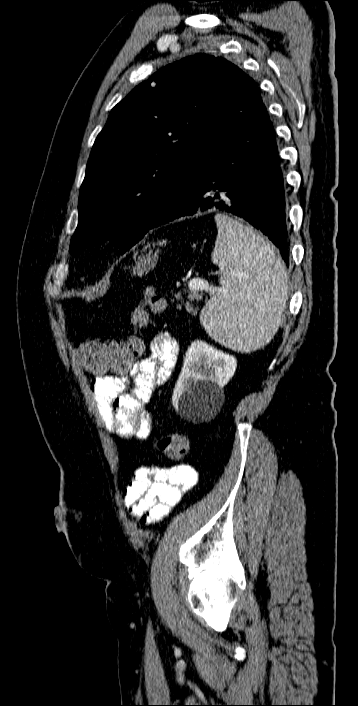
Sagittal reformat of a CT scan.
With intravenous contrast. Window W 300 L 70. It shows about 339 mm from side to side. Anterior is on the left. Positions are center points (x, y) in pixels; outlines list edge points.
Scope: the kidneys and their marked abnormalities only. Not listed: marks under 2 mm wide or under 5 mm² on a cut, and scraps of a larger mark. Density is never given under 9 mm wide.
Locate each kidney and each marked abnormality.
Left kidney tissue: outline (196, 340) (202, 340) (212, 345) (218, 350) (223, 350) (225, 353) (229, 353) (233, 356) (236, 360) (235, 374) (227, 384) (225, 391) (211, 380) (195, 380) (191, 382) (184, 388) (183, 393) (174, 406) (172, 401) (172, 394) (177, 379) (183, 368) (185, 353) (190, 344).
| Finding | Site and notes | Size | Density | Location |
|---|---|---|---|---|
| focal lesion, left kidney | lower third | 48 mm | mean about 5 HU, lower than the kidney tissue beside it (about 110 HU) | outline (193, 380) (213, 380) (215, 383) (219, 385) (220, 388) (222, 388) (223, 393) (225, 395) (220, 412) (208, 423) (191, 423) (186, 421) (177, 414) (176, 404) (178, 399) (183, 392) (184, 387) |